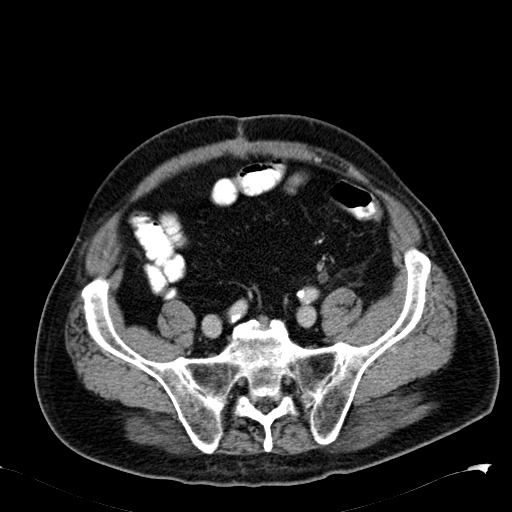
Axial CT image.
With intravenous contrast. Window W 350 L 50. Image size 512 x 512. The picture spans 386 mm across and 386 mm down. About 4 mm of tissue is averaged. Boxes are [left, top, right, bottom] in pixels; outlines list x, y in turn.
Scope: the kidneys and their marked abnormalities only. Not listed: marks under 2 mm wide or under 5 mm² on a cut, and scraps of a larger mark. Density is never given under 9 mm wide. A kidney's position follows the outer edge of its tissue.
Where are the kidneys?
No kidney is on this slice, which lies about 5 cm below the level of the kidney.
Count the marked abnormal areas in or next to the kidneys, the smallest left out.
None.